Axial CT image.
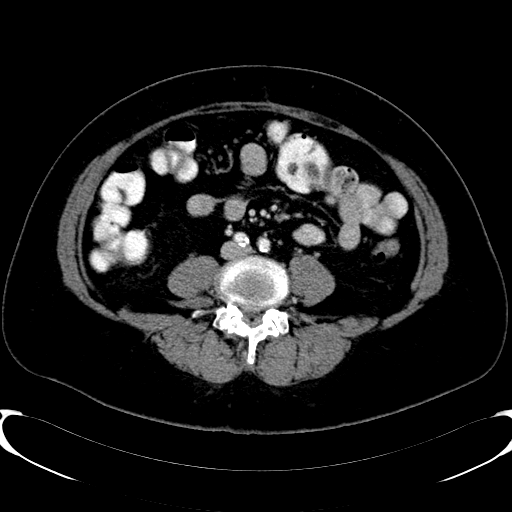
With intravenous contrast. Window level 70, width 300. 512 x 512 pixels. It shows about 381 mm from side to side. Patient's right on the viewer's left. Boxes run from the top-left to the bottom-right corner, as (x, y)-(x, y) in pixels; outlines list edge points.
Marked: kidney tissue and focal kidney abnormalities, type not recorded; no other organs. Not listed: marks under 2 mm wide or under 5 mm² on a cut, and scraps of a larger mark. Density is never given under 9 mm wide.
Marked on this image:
No kidney is on this slice, which lies less than 3 cm below the level of the kidneys.